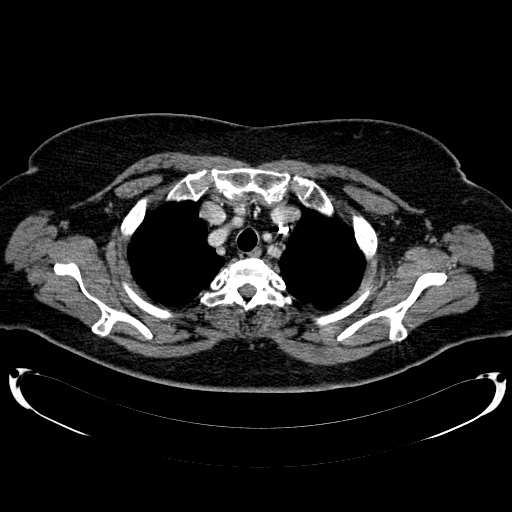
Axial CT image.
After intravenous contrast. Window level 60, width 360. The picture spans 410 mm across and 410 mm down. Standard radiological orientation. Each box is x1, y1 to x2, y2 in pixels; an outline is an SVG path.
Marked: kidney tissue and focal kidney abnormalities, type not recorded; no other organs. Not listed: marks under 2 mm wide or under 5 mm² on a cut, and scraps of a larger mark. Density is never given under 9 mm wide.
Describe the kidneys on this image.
No kidney is on this slice, which lies roughly 29 cm above the level of the kidney.